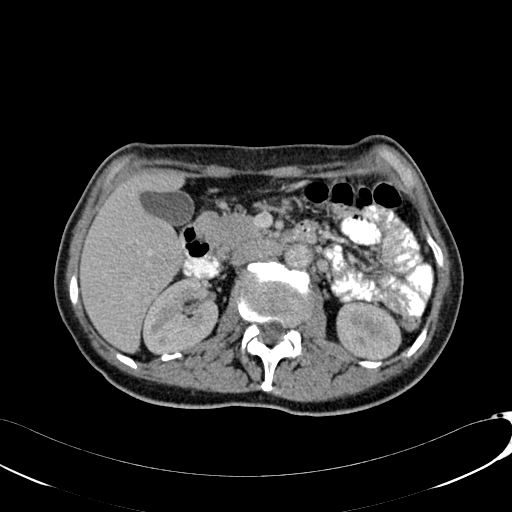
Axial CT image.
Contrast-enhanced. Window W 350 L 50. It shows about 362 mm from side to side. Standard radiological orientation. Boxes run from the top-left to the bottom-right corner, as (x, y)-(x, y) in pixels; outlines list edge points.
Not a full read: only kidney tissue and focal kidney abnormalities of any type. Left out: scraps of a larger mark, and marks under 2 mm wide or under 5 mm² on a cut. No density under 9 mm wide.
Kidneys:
Right kidney tissue: (141, 276)-(220, 356); the slice crosses its interpolar region. Left kidney tissue: (335, 300)-(403, 361), at the level of its lower pole.
No focal abnormality is marked in either kidney on this image.